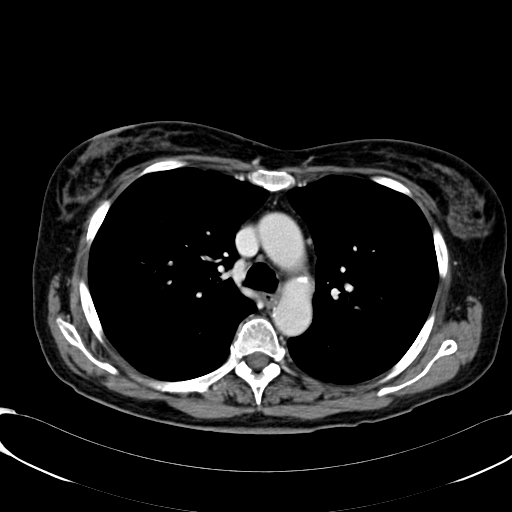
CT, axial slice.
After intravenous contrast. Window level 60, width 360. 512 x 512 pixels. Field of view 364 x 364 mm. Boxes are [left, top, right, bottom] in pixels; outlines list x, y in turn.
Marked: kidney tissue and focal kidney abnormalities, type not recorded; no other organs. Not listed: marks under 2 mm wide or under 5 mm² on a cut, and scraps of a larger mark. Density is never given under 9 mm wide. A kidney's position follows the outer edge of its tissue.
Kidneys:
This slice is roughly 19 cm above the level of the kidneys and shows no kidney.